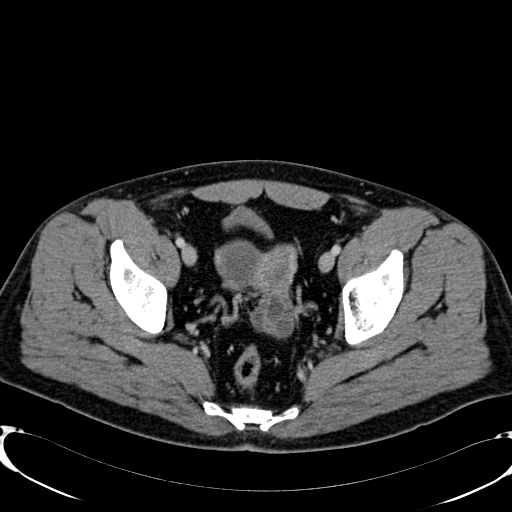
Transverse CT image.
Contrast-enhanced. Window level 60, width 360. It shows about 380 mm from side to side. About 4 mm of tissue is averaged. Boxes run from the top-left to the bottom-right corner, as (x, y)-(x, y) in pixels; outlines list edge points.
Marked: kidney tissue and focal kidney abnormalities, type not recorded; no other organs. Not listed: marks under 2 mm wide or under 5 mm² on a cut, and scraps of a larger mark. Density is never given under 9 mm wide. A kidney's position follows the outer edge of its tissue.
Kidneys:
No kidney is on this slice, which lies roughly 18 cm below the level of the kidneys.